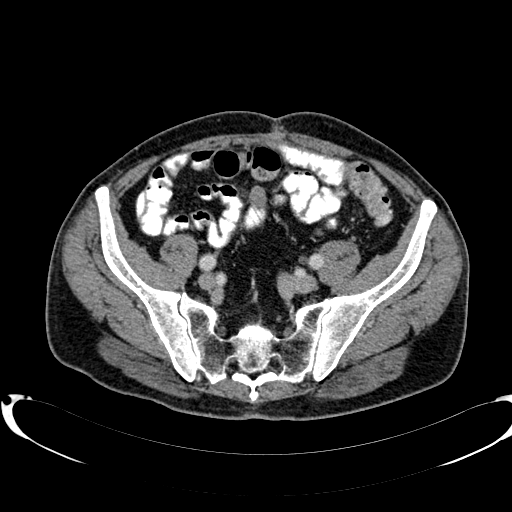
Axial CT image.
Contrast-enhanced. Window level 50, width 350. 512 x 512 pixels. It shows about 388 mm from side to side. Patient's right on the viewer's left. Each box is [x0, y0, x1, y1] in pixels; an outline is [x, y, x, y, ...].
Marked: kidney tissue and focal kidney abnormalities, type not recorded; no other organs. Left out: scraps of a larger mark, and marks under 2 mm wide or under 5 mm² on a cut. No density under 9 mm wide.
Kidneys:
The slice lies below the level of the kidneys, by roughly 7 cm; no kidney tissue is cut.